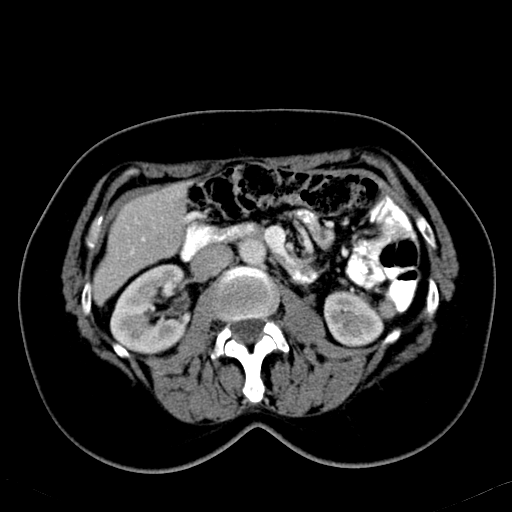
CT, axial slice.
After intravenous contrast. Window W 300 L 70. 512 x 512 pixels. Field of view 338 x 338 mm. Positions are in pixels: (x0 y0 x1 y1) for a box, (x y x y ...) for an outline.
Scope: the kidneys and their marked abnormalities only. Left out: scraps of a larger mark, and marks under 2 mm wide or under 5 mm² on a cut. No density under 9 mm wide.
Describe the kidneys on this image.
Right kidney (108 262 187 356), at the level of its interpolar region. Left kidney (321 289 386 349), at the level of its lower pole.
No abnormality is recorded in either kidney on this cut.